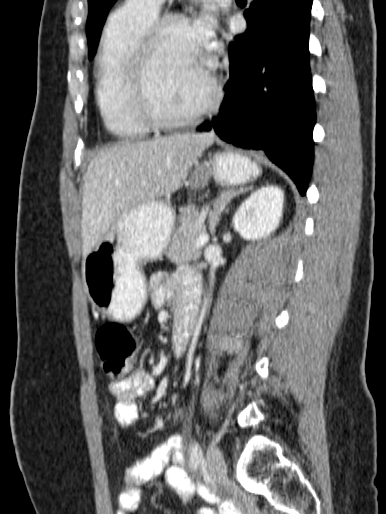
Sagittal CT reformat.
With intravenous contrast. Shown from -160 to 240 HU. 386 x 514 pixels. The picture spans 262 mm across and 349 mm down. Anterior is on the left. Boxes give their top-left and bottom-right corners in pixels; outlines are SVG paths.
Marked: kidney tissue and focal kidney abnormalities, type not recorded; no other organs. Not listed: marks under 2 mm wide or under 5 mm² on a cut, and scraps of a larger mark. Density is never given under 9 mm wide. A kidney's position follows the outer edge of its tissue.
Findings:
Left kidney tissue: outline M264 185L277 186L280 188L284 195L280 208V212L282 215L281 221L278 229L274 232H271L264 238H257L253 241H247L239 236L232 223V219L236 210L244 201L251 194H253L256 190H258Z.
The left kidney shows no marked focal lesion here.